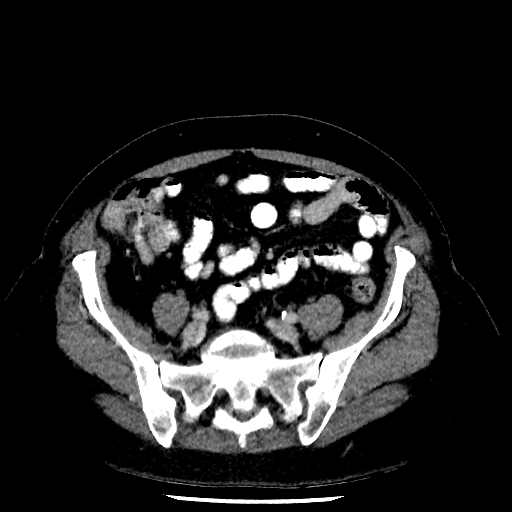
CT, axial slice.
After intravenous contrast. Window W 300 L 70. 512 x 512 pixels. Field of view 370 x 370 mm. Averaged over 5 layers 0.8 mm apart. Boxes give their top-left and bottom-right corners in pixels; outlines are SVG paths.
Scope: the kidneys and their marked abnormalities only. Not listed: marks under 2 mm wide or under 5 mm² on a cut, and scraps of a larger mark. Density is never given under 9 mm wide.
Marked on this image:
The slice lies below the level of the kidneys, by about 5 cm; no kidney tissue is cut.